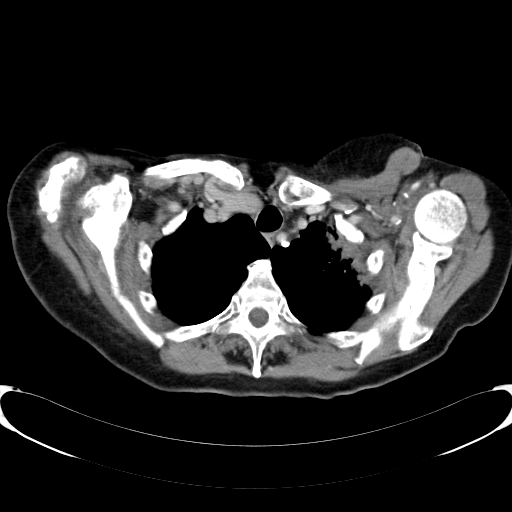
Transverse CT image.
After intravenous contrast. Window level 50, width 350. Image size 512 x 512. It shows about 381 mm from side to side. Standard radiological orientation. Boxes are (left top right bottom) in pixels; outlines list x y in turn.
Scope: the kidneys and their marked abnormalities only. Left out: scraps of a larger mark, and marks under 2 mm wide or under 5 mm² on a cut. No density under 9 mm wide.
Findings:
No kidney is on this slice, which lies about 18 cm above the level of the kidneys.